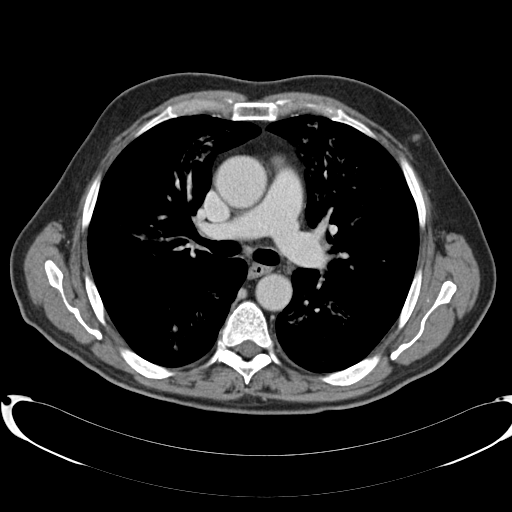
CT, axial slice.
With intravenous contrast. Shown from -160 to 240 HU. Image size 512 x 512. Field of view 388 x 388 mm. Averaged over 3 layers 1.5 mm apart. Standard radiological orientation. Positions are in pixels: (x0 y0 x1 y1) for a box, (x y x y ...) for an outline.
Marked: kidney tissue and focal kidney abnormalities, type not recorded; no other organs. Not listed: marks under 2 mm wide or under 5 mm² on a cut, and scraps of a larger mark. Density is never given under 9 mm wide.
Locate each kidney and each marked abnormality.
The slice lies above the level of the kidneys, by roughly 18 cm; no kidney tissue is cut.